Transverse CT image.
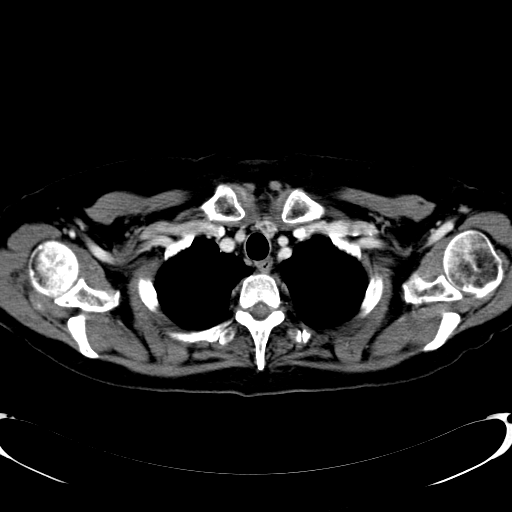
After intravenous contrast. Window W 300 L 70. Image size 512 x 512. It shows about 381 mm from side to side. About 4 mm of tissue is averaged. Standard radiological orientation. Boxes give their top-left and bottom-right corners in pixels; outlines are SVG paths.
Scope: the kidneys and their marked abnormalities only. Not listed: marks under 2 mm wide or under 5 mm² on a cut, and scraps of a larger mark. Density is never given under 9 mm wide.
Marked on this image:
The slice lies above the level of the kidney, by roughly 24 cm; no kidney tissue is cut.